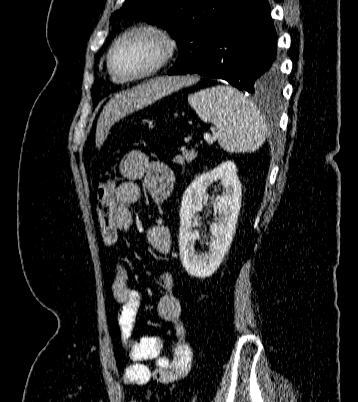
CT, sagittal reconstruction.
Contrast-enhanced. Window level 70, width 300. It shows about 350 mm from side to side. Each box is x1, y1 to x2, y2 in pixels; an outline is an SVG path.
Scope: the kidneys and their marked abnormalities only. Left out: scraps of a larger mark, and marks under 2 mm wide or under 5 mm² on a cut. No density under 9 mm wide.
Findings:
The left renal parenchyma is at x1=177 y1=159 x2=243 y2=280.
The left kidney shows no marked focal lesion here.